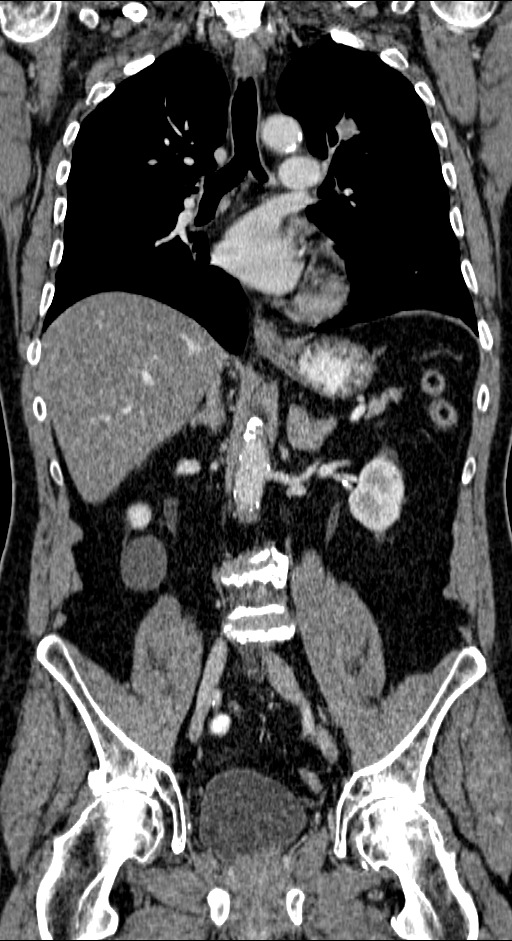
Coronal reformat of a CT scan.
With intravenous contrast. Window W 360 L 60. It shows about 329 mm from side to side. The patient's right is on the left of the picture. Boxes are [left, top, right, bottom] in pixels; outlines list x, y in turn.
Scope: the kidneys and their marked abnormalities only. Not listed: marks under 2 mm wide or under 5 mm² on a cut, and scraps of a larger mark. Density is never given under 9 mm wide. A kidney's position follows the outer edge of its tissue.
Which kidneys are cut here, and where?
The right renal parenchyma is at [127, 502, 153, 530]. Left kidney tissue: [346, 453, 405, 537].
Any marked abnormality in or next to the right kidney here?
Yes. Focal lesion of the right kidney, lower pole, 37 x 30 mm, outline [144, 535, 153, 535, 156, 539, 161, 542, 164, 547, 166, 553, 166, 572, 161, 583, 155, 588, 149, 591, 136, 591, 127, 586, 122, 578, 122, 553, 123, 549, 127, 548, 135, 539, 139, 539]; separate from the kidney tissue on this cut, joined to it elsewhere; average density 15 HU, near water density.
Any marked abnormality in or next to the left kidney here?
None to list on this cut.